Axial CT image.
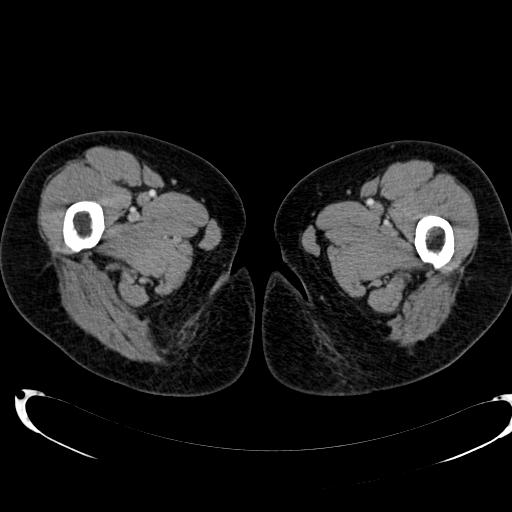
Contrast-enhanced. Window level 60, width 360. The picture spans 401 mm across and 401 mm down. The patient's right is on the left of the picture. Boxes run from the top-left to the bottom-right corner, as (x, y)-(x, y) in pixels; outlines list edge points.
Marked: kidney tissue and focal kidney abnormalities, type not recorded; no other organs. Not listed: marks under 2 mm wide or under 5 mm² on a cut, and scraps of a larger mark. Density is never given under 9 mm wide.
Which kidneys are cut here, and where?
This slice is about 23 cm below the level of the kidneys and shows no kidney.
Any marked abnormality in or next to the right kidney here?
No.
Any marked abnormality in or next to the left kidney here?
No.